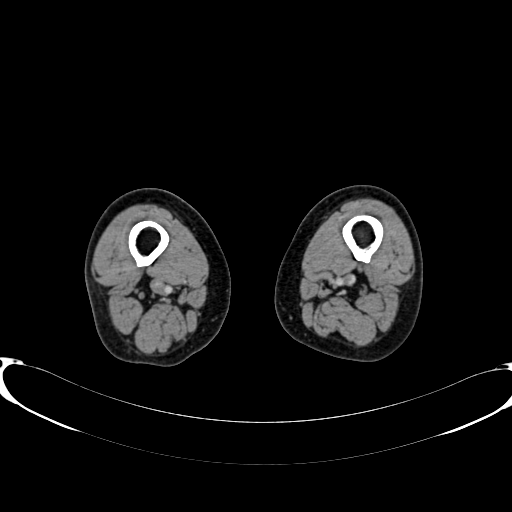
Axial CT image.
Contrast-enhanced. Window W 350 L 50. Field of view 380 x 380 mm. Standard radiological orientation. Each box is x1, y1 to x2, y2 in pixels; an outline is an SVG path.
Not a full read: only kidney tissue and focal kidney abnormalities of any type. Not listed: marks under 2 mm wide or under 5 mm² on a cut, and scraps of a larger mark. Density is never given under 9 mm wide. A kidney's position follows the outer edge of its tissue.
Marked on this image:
This slice is about 44 cm below the level of the kidneys and shows no kidney.